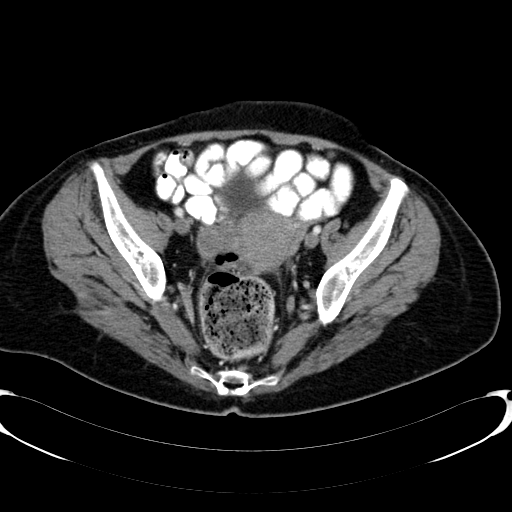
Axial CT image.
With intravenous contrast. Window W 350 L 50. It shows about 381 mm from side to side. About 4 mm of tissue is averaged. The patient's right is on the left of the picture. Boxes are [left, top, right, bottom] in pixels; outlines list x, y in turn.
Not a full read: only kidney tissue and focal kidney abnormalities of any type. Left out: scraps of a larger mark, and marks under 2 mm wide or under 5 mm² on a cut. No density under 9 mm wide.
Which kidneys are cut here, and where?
No kidney is on this slice, which lies roughly 11 cm below the level of the kidneys.
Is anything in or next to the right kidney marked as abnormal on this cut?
No.
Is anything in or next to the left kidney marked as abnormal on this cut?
No.